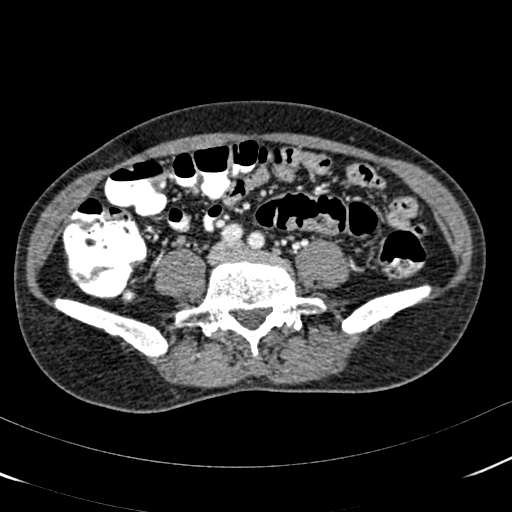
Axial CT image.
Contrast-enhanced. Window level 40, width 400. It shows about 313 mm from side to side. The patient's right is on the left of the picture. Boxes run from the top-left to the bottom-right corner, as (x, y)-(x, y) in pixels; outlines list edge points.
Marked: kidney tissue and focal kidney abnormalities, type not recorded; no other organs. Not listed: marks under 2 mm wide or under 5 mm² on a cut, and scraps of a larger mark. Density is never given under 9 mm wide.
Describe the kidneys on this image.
No kidney is on this slice, which lies roughly 4 cm below the level of the kidneys.